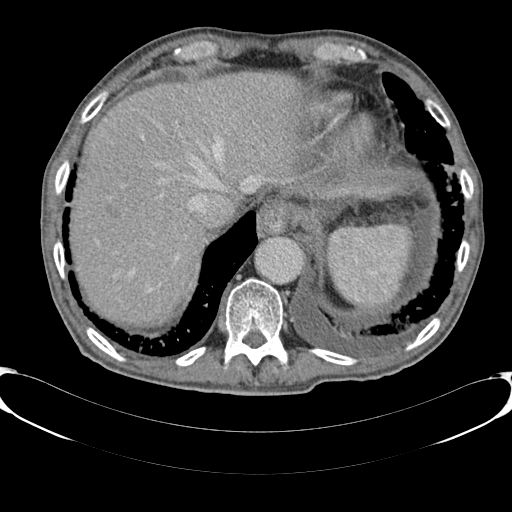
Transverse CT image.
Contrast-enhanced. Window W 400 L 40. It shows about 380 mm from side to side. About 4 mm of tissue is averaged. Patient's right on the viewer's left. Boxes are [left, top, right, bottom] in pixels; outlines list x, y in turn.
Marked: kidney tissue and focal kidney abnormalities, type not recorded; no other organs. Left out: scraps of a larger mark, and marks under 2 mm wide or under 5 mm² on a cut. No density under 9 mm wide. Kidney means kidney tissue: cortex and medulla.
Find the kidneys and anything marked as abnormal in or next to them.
The slice lies above the level of the kidneys, by less than 3 cm; no kidney tissue is cut.